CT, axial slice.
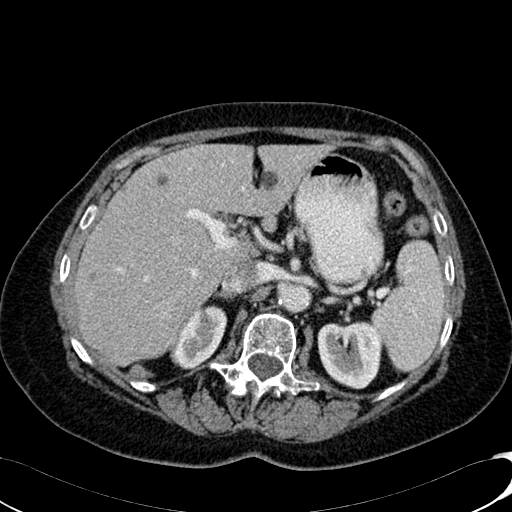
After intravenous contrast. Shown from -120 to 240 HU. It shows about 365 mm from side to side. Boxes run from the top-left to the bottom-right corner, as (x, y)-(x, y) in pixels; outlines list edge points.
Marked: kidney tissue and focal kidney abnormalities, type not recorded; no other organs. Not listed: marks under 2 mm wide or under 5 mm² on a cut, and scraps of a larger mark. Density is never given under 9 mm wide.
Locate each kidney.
Right kidney tissue: outline (208, 307) (215, 307) (216, 309) (222, 310) (222, 312) (225, 314) (226, 327) (223, 333) (222, 341) (220, 342) (216, 351) (201, 365) (197, 366) (194, 369) (182, 368) (174, 361) (173, 358) (175, 341) (177, 340) (178, 335) (180, 334) (182, 327) (187, 322) (188, 318) (196, 310) (204, 310), at the level of its upper pole. Left kidney tissue: outline (356, 323) (365, 323) (369, 324) (371, 327) (377, 328) (382, 337) (382, 346) (380, 347) (379, 369) (377, 370) (375, 379) (363, 389) (353, 389) (352, 387) (346, 386) (345, 384) (339, 383) (336, 380) (332, 379) (325, 370) (323, 363) (321, 362) (320, 351) (318, 351) (318, 332) (324, 325) (338, 324) (344, 327) (345, 325) (351, 325); the slice crosses its upper pole.
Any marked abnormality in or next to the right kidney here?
Yes. Lesion of the right kidney, at (204, 318)-(209, 324); seen only at its margin on this cut.
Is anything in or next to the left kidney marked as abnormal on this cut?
No. The left kidney shows no marked lesion here.